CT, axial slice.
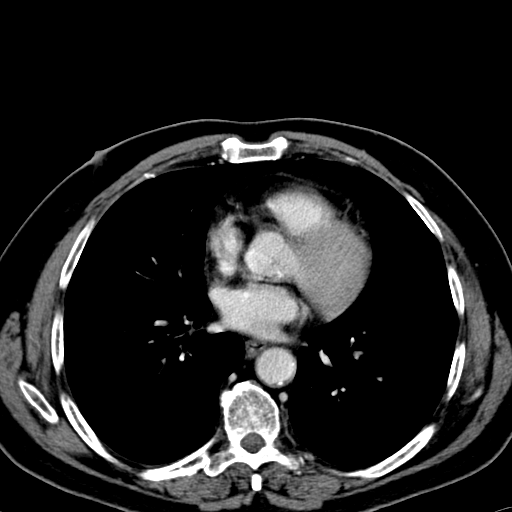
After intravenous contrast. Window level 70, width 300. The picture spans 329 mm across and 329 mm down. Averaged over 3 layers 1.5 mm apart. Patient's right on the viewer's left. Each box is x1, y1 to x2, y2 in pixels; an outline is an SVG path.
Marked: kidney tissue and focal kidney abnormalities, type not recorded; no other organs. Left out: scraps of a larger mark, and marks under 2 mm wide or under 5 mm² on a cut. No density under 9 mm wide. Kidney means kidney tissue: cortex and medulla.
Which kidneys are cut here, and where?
This slice is about 9 cm above the level of the kidneys and shows no kidney.
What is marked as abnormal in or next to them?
None.